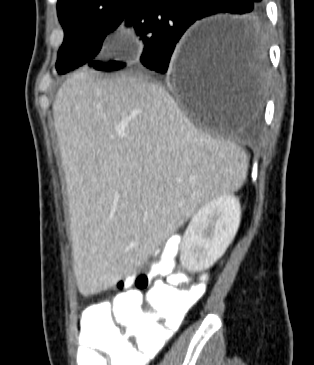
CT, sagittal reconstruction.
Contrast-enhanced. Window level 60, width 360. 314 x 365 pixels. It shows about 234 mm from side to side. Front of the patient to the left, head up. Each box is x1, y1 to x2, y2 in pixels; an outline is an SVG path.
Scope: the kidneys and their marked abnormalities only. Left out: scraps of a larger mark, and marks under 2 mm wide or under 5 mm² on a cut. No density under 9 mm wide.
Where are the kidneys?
Right kidney tissue: x1=178 y1=194 x2=242 y2=274.
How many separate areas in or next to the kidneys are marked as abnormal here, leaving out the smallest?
None.
The right kidney shows no marked lesion here.